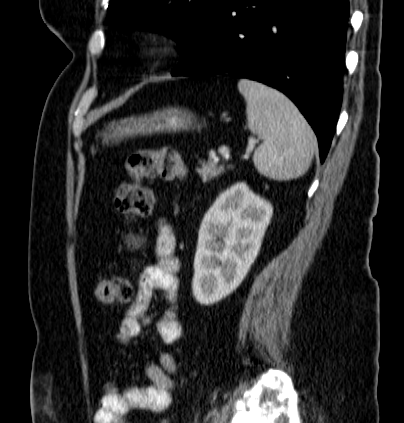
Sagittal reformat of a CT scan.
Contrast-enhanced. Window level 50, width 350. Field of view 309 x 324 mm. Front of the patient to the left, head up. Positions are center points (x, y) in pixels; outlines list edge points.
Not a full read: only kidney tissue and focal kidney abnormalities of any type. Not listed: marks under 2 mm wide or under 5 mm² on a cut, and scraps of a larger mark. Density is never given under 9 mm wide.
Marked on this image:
Left kidney tissue: outline (237, 182) (244, 182) (255, 194) (265, 198) (272, 207) (273, 215) (262, 239) (258, 255) (249, 268) (242, 282) (235, 290) (215, 304) (198, 304) (197, 298) (194, 294) (192, 280) (194, 276) (194, 258) (199, 228) (210, 206) (216, 201) (217, 197).
The left kidney shows no marked lesion here.